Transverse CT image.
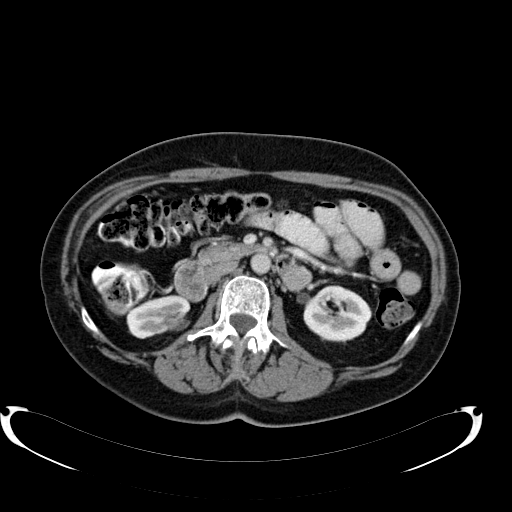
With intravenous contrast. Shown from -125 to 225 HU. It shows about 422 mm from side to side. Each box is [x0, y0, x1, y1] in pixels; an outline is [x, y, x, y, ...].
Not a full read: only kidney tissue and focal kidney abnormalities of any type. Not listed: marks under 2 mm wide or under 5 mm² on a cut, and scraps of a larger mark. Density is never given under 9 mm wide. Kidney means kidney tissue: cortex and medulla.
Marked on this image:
Right kidney [125, 294, 191, 340], at the level of its lower pole. Left kidney [302, 284, 373, 343].
No focal lesion is recorded in either kidney on this cut.